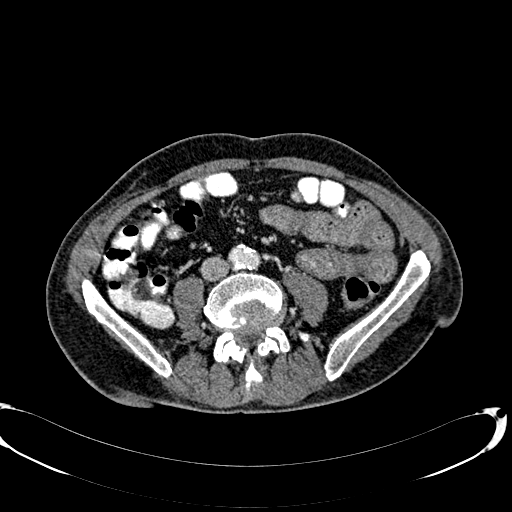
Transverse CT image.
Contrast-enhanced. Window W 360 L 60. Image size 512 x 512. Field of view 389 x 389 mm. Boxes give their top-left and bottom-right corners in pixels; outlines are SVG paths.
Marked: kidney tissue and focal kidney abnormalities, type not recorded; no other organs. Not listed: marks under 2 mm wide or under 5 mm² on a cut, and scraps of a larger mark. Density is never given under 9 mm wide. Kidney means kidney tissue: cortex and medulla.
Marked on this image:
The slice lies below the level of the kidney, by about 3 cm; no kidney tissue is cut.